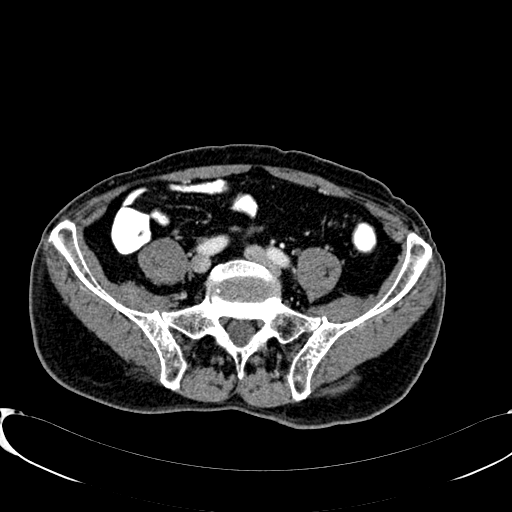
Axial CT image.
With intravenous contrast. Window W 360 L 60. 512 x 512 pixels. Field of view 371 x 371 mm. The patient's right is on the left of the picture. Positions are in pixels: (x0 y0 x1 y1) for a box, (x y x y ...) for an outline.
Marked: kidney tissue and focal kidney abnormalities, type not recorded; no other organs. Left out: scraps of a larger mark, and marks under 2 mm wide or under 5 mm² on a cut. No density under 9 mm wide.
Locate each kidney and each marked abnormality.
No kidney is on this slice, which lies roughly 8 cm below the level of the kidneys.